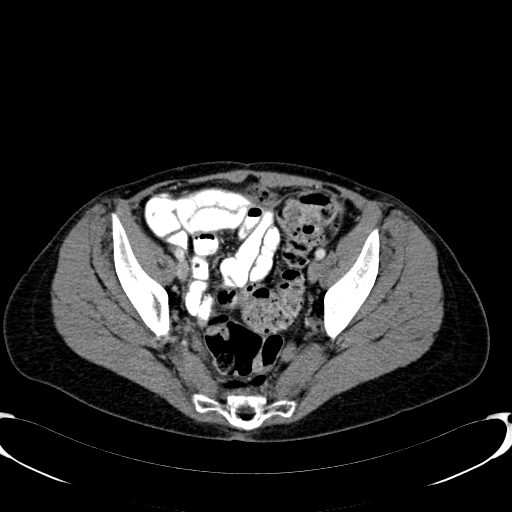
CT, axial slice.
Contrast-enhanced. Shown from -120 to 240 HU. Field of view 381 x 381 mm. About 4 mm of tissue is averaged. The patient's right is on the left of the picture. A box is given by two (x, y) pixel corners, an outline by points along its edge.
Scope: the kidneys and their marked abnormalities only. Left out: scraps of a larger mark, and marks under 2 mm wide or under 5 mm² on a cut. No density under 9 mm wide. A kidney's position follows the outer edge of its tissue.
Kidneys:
No kidney is on this slice, which lies roughly 13 cm below the level of the kidneys.